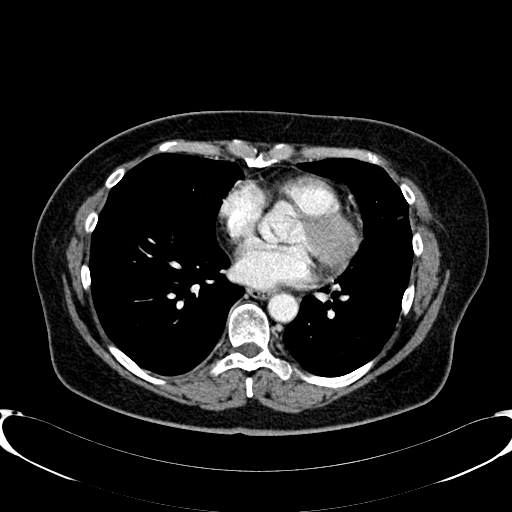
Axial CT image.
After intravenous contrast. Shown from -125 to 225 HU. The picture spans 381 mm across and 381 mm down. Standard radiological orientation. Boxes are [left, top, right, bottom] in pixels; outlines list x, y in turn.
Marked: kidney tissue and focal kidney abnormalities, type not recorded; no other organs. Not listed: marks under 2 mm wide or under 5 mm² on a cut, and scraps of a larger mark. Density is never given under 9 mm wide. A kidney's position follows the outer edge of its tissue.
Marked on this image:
This slice is roughly 11 cm above the level of the kidneys and shows no kidney.